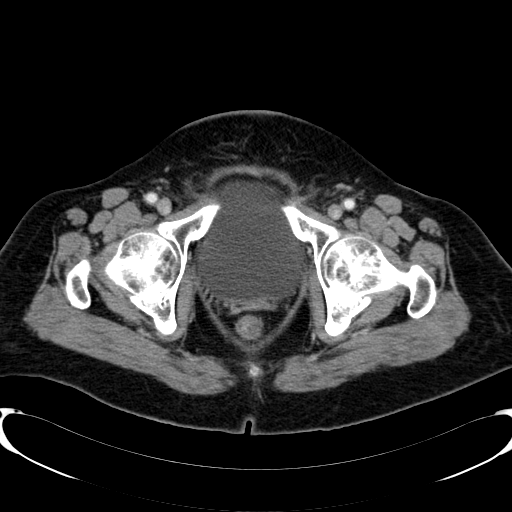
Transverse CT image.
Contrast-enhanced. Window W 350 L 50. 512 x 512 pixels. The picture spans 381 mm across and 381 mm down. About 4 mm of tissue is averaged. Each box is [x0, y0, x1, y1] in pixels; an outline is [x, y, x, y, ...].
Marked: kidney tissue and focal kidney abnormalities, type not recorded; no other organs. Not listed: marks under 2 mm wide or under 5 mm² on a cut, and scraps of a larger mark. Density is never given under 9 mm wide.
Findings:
This slice is about 17 cm below the level of the kidneys and shows no kidney.